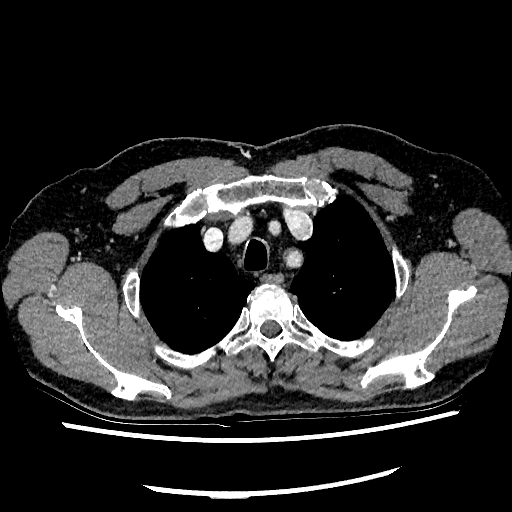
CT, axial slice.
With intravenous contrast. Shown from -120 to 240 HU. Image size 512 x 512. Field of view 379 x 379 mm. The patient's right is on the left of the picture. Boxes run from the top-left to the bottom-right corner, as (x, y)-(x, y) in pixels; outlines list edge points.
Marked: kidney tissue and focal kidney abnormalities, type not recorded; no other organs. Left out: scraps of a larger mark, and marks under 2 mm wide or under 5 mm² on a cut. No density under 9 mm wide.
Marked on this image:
No kidney is on this slice, which lies about 24 cm above the level of the kidneys.